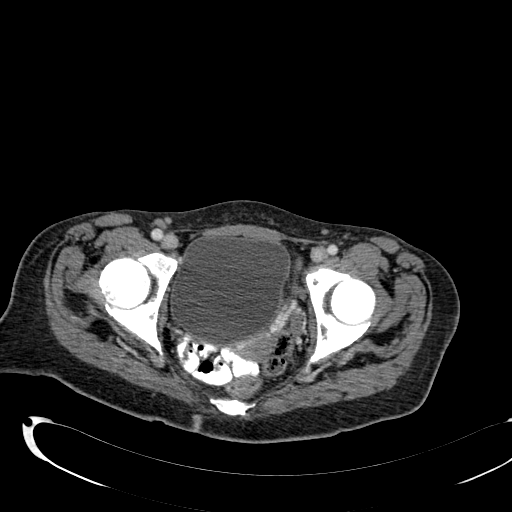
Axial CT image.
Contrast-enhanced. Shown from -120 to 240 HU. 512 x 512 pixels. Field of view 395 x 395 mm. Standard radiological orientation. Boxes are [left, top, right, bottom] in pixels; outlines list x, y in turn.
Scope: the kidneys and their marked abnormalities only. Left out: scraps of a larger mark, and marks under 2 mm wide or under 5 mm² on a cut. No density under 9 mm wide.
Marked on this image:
No kidney is on this slice, which lies roughly 13 cm below the level of the kidneys.